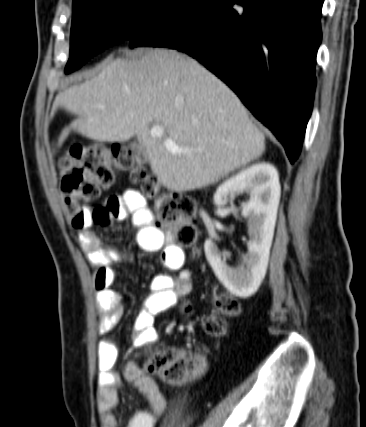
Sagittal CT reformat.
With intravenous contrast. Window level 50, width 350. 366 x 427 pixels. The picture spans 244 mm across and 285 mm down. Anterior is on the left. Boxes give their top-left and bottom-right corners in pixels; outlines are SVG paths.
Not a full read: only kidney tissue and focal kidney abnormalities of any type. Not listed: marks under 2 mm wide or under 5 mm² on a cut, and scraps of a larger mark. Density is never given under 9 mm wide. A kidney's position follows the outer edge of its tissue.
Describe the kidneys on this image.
The right renal parenchyma is at x1=203 y1=161 x2=283 y2=301.
The right kidney shows no marked focal abnormality here.